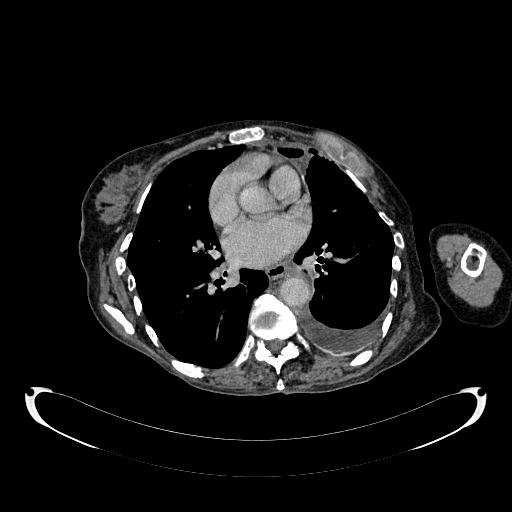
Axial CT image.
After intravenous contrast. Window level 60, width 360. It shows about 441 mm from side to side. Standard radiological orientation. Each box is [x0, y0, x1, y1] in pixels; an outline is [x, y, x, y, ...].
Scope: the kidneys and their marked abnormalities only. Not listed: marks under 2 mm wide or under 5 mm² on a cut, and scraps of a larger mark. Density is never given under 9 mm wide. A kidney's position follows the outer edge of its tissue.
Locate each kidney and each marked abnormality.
This slice is about 9 cm above the level of the kidneys and shows no kidney.